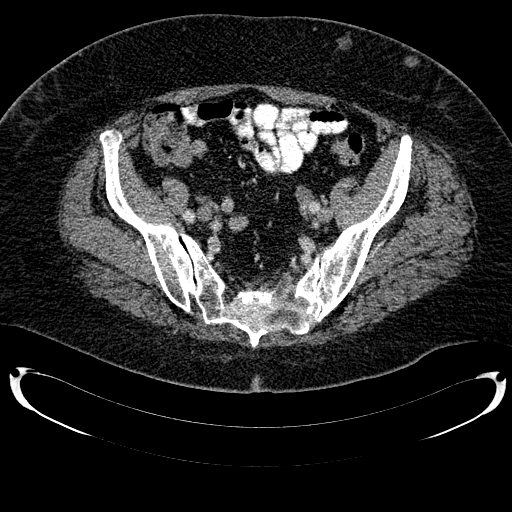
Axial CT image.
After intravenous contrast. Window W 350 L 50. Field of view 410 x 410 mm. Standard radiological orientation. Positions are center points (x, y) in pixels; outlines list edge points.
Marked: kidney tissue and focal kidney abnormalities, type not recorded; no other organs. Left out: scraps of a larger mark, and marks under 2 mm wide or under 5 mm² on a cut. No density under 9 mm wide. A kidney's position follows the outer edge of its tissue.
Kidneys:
This slice is about 8 cm below the level of the kidney and shows no kidney.